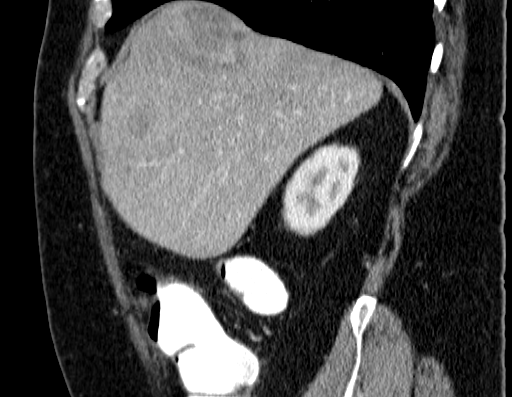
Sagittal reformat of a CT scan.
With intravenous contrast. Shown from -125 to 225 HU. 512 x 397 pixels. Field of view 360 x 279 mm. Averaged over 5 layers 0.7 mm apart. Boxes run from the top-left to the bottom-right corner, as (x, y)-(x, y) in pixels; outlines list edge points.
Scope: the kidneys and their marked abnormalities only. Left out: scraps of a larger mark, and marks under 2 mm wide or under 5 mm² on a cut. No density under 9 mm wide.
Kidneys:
Right kidney tissue: (281, 142)-(361, 236).
No focal lesion is recorded in the right kidney on this cut.